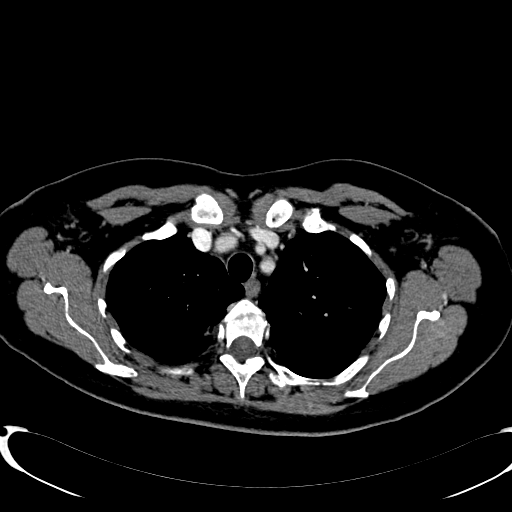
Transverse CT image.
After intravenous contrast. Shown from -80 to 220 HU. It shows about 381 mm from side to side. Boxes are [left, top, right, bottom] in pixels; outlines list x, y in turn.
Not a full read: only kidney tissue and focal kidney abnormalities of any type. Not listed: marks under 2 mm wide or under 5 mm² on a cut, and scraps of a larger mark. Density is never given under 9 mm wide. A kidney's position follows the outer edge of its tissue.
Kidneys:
The slice lies above the level of the kidneys, by about 21 cm; no kidney tissue is cut.